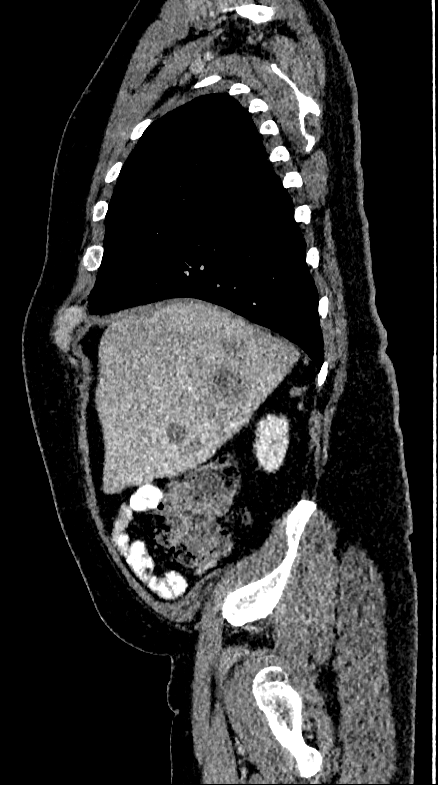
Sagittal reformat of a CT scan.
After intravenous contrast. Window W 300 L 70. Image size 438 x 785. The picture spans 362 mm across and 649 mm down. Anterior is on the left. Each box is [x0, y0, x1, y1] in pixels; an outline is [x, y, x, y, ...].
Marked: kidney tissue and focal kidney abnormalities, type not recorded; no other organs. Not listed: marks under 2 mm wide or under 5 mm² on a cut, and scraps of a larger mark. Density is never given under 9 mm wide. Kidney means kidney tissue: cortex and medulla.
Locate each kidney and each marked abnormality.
Right kidney [252, 413, 291, 471].
No focal abnormality is marked in the right kidney on this image.